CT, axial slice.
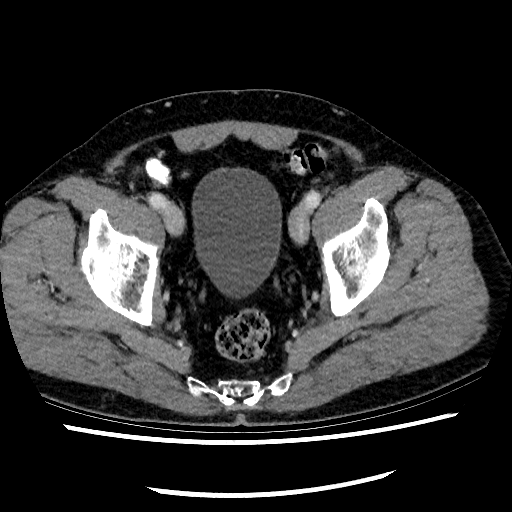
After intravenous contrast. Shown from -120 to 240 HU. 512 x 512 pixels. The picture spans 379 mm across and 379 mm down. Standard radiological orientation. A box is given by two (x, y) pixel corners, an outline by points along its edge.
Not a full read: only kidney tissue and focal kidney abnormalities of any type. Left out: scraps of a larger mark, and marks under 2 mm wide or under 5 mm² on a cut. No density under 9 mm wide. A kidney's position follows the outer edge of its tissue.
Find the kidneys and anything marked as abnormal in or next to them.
No kidney is on this slice, which lies roughly 15 cm below the level of the kidneys.